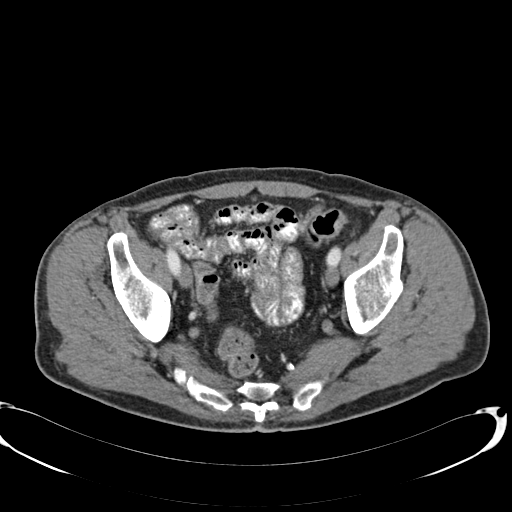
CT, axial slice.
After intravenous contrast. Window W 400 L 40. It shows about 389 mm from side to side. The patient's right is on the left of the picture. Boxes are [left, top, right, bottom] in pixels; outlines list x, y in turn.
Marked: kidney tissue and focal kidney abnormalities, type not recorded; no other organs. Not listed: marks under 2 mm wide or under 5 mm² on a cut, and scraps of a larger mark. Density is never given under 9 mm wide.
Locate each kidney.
No kidney is on this slice, which lies roughly 12 cm below the level of the kidney.
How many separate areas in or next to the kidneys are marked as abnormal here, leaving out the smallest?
None.